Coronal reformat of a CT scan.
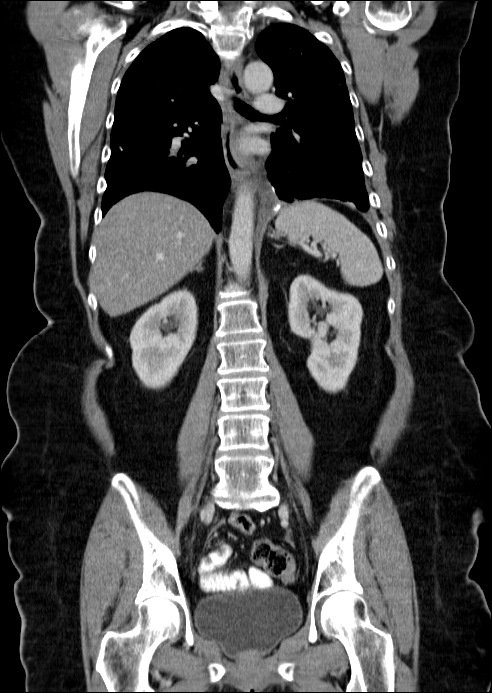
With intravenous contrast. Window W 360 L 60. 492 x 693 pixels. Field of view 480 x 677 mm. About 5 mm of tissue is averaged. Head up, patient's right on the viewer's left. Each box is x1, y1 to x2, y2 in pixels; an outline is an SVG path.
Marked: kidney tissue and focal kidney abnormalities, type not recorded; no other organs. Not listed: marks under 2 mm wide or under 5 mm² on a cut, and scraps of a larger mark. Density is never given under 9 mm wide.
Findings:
Right kidney tissue: outline M179 291L188 292L195 301L197 311V331L195 333L190 349L171 378L161 386H151L145 384L142 381L138 372L133 367L132 345L130 341V334L135 324L151 307L159 304L169 295Z. Left kidney tissue: outline M300 275H307L314 278L320 284L334 292L344 293L353 296L362 308L363 314L362 323L360 326V343L357 352V361L348 376L344 387L341 390H326L316 380L308 365V359L312 351V341L308 338L301 337L291 328L289 315L290 291L295 279Z.
No focal abnormality is recorded in either kidney on this cut.